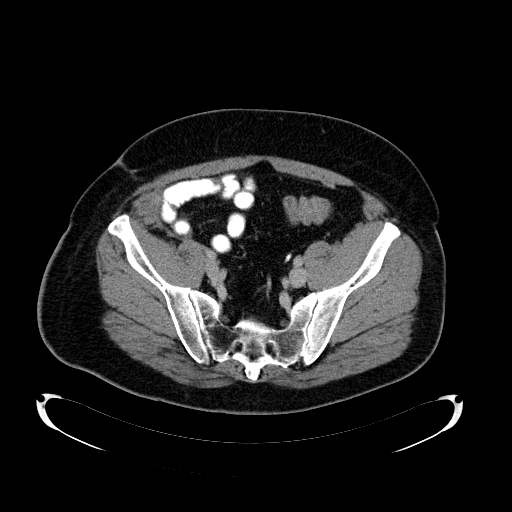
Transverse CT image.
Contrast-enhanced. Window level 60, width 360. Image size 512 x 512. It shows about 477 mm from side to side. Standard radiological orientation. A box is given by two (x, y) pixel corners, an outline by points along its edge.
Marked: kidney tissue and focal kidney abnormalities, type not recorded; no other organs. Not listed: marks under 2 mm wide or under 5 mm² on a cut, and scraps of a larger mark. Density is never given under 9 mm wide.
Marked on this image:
This slice is roughly 12 cm below the level of the kidneys and shows no kidney.